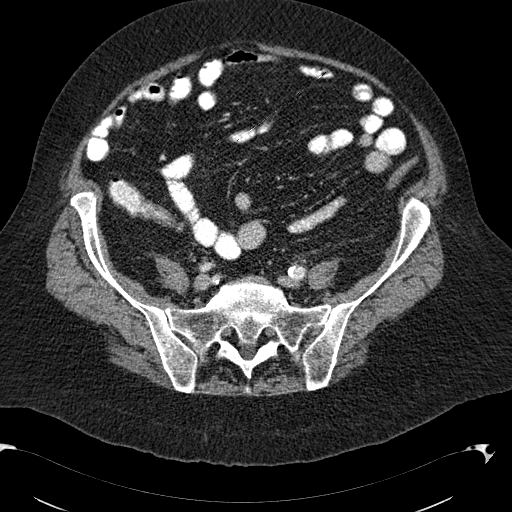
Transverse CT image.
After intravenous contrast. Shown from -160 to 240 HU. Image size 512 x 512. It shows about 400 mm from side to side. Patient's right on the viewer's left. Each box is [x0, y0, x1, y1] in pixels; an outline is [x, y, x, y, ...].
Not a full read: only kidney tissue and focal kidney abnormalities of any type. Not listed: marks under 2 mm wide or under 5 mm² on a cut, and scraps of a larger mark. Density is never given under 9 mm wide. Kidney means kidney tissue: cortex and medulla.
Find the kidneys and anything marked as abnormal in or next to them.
This slice is roughly 7 cm below the level of the kidneys and shows no kidney.